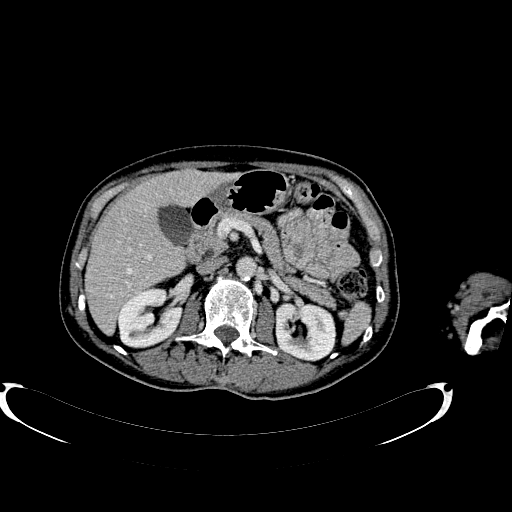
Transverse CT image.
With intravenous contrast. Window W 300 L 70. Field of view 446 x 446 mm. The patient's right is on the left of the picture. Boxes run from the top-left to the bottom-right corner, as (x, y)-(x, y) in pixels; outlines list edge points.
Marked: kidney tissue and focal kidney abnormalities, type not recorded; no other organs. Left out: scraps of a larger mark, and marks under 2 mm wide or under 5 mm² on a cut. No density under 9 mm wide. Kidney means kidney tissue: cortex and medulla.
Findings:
The right renal parenchyma is at (116, 287)-(184, 350); the slice crosses its interpolar region. Left kidney tissue: (274, 302)-(337, 363).
[{"finding": "focal abnormality", "kidney": "right", "notes": "under 5 mm on this cut", "location": "(128, 333)-(135, 338)"}]
No focal abnormality is marked in the left kidney on this image.